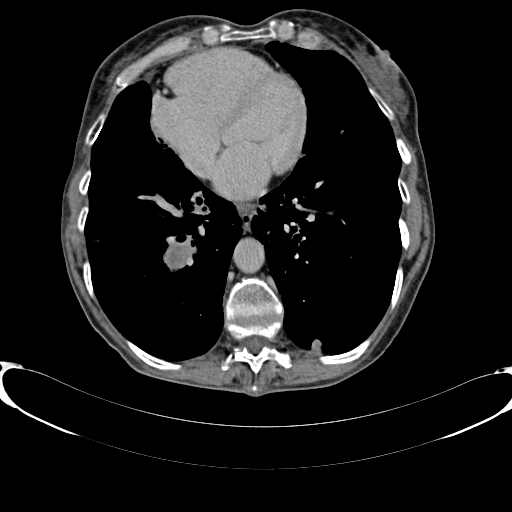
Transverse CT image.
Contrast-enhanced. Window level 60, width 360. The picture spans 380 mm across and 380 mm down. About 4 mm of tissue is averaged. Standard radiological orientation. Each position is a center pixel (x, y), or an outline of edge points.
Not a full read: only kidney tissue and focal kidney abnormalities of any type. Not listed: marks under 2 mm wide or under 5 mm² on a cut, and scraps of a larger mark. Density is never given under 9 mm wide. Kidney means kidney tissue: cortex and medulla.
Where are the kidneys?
No kidney is on this slice, which lies roughly 5 cm above the level of the kidneys.
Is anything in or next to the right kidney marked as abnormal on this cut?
No.
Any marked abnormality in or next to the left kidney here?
No.